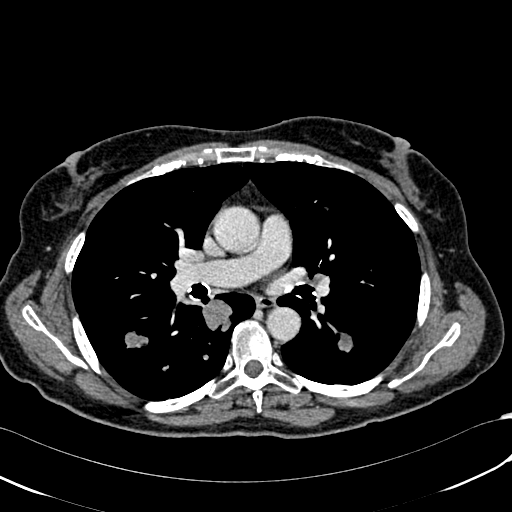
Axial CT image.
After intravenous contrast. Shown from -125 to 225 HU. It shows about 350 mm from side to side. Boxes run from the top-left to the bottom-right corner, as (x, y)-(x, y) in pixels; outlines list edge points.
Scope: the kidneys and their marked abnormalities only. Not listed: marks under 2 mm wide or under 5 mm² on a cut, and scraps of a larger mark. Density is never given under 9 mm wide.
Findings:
The slice lies above the level of the kidneys, by about 15 cm; no kidney tissue is cut.